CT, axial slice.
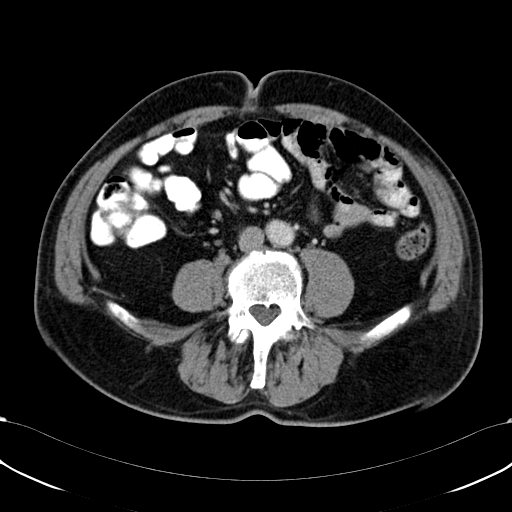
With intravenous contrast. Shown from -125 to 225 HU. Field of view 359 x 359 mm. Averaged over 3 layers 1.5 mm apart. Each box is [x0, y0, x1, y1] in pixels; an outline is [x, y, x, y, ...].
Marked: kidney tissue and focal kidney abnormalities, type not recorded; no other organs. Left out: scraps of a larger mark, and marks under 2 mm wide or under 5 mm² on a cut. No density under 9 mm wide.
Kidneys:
No kidney is on this slice, which lies less than 3 cm below the level of the kidneys.